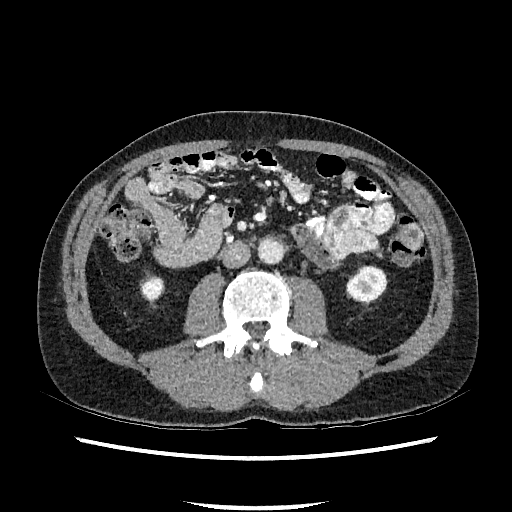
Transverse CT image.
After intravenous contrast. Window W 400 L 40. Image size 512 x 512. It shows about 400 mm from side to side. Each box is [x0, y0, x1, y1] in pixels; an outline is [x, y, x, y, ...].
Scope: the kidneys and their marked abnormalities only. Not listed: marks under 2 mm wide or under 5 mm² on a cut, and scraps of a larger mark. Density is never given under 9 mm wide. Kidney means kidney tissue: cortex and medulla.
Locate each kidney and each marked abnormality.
Right kidney tissue: [140, 274, 166, 303], at the level of its lower pole. Left kidney [346, 264, 389, 304], cut through its lower pole.
No focal abnormality is marked in either kidney on this image.